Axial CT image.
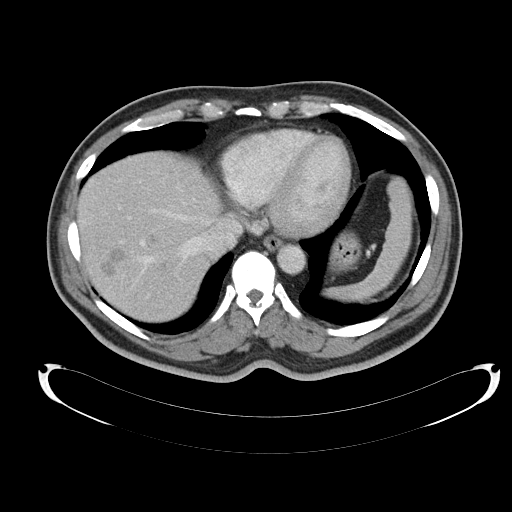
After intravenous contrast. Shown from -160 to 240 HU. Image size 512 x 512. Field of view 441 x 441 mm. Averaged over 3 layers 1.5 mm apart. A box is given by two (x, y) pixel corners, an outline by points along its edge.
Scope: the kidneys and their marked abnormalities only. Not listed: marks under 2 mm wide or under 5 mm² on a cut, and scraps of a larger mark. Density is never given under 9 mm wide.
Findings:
This slice is roughly 5 cm above the level of the kidneys and shows no kidney.